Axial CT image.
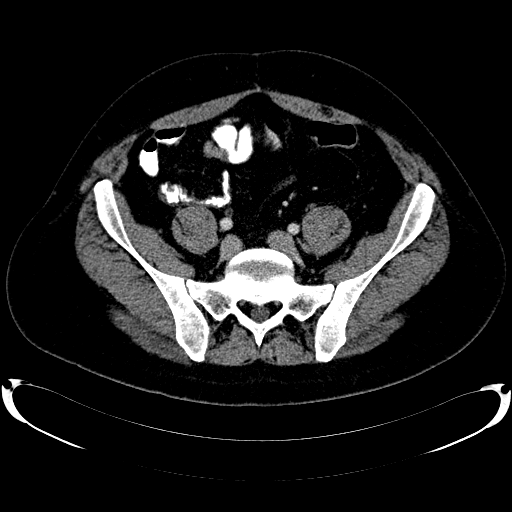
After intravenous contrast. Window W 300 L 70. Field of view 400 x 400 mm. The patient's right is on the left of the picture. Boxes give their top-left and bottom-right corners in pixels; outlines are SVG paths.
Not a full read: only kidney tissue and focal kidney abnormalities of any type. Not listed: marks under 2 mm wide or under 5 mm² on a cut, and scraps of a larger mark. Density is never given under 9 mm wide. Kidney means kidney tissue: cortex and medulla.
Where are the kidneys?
This slice is about 9 cm below the level of the kidneys and shows no kidney.
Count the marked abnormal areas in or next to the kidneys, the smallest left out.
None.